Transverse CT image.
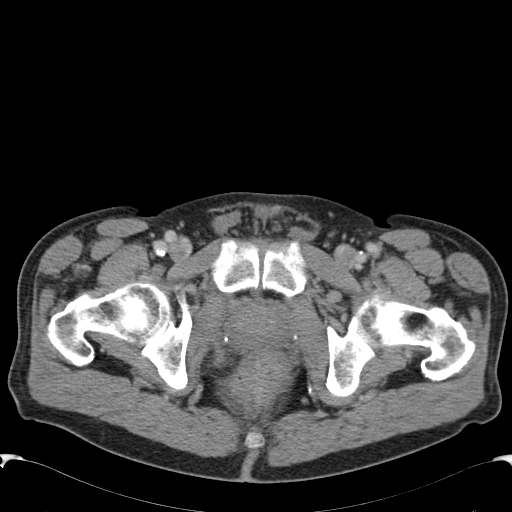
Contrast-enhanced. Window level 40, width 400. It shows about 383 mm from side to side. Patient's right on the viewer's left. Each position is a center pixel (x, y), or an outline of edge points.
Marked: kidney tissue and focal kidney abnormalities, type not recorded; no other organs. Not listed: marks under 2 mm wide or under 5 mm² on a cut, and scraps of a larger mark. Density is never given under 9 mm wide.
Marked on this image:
The slice lies below the level of the kidneys, by roughly 19 cm; no kidney tissue is cut.